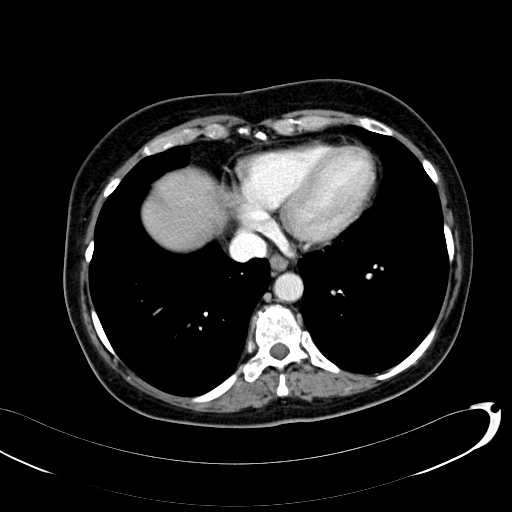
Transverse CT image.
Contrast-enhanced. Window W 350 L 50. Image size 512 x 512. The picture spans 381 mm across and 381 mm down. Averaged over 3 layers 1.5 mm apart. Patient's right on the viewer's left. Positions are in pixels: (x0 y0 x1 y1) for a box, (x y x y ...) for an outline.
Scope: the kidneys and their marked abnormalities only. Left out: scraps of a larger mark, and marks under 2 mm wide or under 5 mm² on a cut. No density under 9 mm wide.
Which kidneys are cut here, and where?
This slice is roughly 8 cm above the level of the kidneys and shows no kidney.
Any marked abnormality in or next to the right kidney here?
No.
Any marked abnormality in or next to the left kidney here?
No.